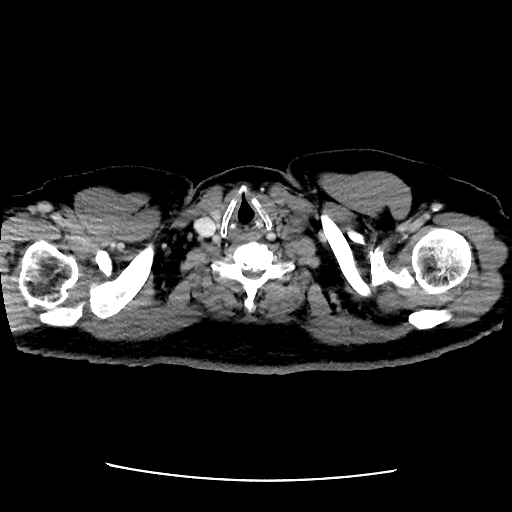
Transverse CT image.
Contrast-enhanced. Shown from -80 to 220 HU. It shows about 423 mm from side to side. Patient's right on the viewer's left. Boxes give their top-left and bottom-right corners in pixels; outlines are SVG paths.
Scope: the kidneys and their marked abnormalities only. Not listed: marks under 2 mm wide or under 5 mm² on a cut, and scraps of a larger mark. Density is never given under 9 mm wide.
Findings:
No kidney is on this slice, which lies about 30 cm above the level of the kidneys.